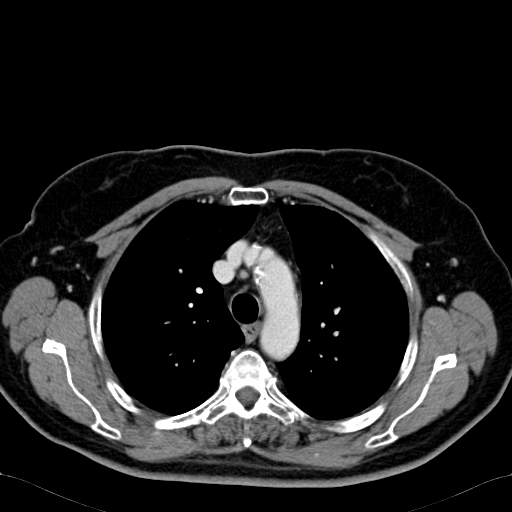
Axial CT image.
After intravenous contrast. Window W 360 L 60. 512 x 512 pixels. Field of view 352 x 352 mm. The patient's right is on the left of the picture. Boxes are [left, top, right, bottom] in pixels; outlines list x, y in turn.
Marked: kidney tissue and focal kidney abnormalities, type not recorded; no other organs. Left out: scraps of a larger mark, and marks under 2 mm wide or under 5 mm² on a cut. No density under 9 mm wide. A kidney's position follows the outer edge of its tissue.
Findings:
The slice lies above the level of the kidney, by roughly 19 cm; no kidney tissue is cut.